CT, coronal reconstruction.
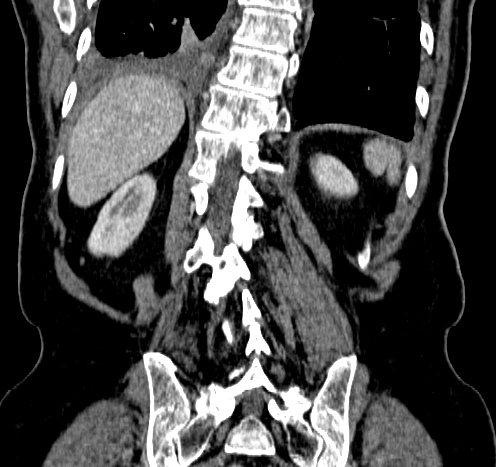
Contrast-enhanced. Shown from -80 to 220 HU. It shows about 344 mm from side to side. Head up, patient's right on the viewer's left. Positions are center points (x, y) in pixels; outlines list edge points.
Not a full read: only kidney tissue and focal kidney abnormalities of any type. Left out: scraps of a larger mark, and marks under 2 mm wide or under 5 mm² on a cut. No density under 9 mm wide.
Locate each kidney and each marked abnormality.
Right kidney tissue: outline (139, 175) (148, 175) (151, 178) (153, 184) (153, 199) (146, 213) (145, 220) (142, 224) (139, 233) (117, 253) (100, 253) (96, 251) (89, 240) (95, 232) (97, 221) (103, 208) (122, 187) (123, 184). Left kidney tissue: outline (323, 156) (331, 156) (342, 162) (343, 165) (352, 174) (352, 178) (355, 180) (355, 185) (357, 188) (356, 192) (340, 193) (335, 190) (323, 190) (323, 188) (315, 181) (313, 175) (313, 169) (316, 165) (316, 159) (321, 158).
No focal lesion is recorded in either kidney on this cut.